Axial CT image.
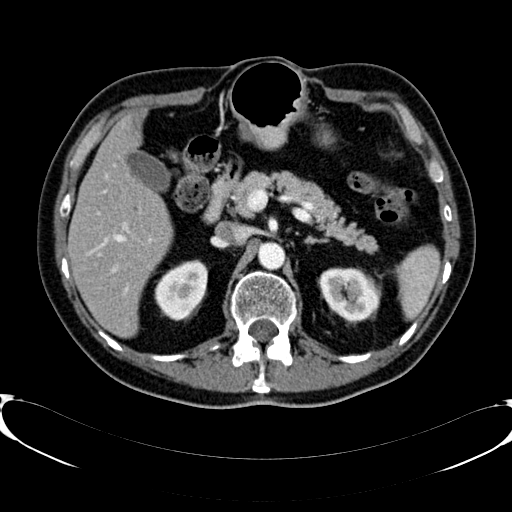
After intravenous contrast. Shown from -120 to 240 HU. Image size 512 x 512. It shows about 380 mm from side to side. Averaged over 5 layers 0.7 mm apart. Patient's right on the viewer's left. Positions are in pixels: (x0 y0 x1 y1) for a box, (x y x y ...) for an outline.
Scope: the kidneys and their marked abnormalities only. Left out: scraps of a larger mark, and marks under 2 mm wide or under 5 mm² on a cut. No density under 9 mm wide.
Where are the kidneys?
Right kidney (153 259 210 321); the slice crosses its upper pole. Left kidney (317 266 382 324); the slice crosses its upper pole.
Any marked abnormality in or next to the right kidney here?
No. No focal abnormality is marked in the right kidney on this image.
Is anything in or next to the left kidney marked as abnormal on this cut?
No. No focal abnormality is marked in the left kidney on this image.